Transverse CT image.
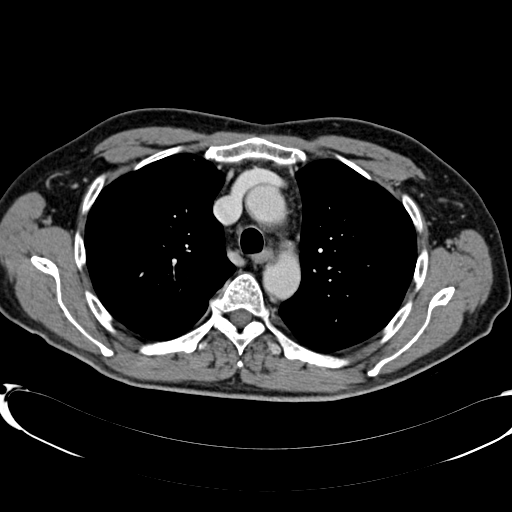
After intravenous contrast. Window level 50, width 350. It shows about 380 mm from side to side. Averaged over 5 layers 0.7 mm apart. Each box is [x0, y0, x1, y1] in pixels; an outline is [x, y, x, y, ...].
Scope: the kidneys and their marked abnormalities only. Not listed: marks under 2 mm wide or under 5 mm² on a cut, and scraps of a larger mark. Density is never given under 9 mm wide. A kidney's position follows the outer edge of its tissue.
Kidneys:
This slice is about 24 cm above the level of the kidney and shows no kidney.